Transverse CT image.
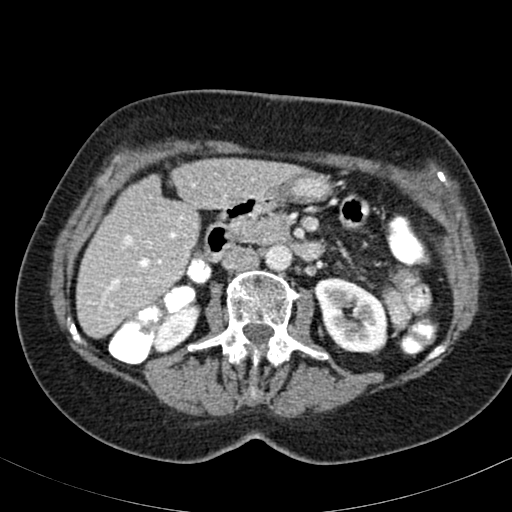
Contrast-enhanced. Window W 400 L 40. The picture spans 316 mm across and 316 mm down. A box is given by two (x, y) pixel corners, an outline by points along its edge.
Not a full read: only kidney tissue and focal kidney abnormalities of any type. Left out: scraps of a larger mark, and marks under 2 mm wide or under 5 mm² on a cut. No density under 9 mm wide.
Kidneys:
Right kidney (152, 303)-(201, 354); the slice crosses its lower pole. The left renal parenchyma is at (312, 277)-(389, 354).
No abnormality is recorded in either kidney on this cut.